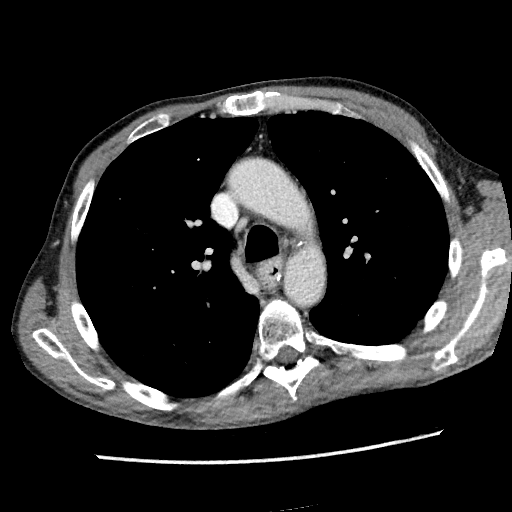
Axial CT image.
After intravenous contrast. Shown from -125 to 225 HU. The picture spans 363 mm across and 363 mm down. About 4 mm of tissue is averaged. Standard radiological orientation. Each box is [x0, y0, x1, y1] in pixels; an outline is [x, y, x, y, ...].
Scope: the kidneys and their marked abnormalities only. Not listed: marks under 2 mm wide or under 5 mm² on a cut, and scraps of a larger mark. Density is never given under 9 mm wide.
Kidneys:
No kidney is on this slice, which lies about 14 cm above the level of the kidneys.